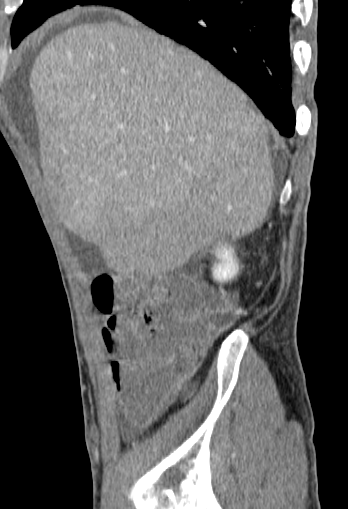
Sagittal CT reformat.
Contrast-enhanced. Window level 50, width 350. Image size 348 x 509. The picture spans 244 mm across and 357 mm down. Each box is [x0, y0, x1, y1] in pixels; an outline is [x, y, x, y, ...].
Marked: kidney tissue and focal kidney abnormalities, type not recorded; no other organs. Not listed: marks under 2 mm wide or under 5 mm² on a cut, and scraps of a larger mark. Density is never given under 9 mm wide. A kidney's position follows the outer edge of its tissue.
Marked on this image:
Right kidney tissue: outline [220, 248, 228, 248, 234, 252, 240, 263, 240, 272, 238, 278, 235, 280, 232, 280, 230, 282, 217, 282, 214, 278, 214, 273, 211, 269, 214, 256, 210, 253, 213, 253].
The right kidney shows no marked focal lesion here.